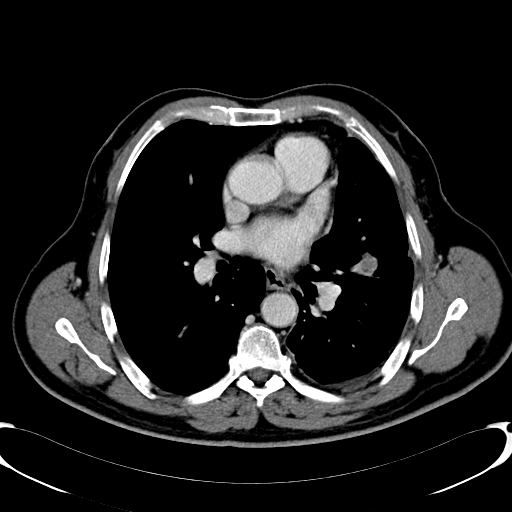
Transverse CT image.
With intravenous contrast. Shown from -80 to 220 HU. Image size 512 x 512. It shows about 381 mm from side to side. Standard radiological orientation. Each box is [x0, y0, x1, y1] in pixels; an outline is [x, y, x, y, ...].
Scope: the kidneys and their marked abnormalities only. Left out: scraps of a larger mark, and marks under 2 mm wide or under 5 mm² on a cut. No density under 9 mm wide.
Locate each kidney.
This slice is about 15 cm above the level of the kidneys and shows no kidney.
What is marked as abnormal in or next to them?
None.